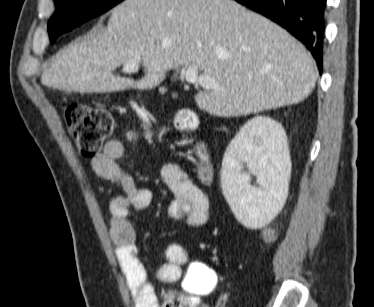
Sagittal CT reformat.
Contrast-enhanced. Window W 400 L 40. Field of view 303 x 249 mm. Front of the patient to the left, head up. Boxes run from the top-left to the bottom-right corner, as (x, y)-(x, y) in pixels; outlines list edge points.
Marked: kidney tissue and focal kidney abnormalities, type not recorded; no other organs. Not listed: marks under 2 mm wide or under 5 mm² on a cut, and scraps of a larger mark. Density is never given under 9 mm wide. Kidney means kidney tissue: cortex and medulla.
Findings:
Right kidney tissue: (219, 115)-(294, 231).
No focal abnormality is recorded in the right kidney on this cut.